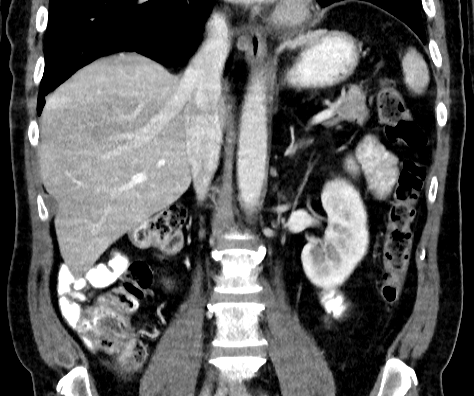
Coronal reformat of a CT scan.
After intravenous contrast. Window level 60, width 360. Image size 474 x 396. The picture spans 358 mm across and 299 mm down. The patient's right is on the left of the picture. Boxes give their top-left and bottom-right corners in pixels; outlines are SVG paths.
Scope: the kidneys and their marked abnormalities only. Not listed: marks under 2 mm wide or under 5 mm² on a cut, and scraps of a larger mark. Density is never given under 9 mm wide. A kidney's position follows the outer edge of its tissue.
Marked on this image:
No right kidney on this image. Left kidney tissue: outline M336 178H341L350 183L357 191L364 205L367 218L368 247L365 255L354 268L344 283L336 288L325 290L314 286L309 281L303 269L302 252L305 244L314 239H322L324 237L328 227V218L322 204L321 193L326 183Z.
The left kidney shows no marked lesion here.